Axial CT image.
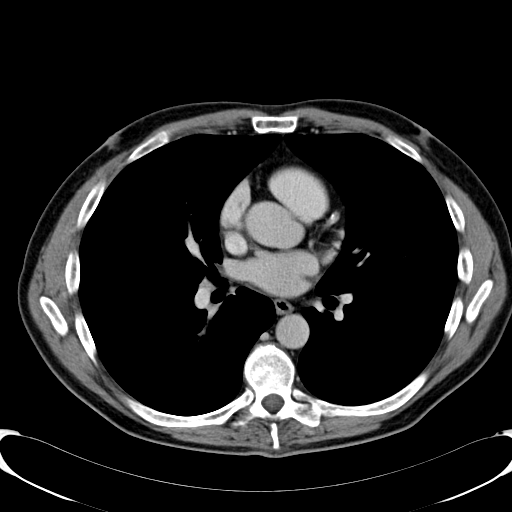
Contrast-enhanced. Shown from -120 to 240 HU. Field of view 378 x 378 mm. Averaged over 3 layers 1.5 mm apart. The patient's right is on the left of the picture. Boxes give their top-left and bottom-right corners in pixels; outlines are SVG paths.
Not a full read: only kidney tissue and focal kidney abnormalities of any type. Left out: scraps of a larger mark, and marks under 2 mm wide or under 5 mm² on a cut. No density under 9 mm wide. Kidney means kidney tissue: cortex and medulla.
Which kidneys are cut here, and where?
This slice is roughly 14 cm above the level of the kidney and shows no kidney.
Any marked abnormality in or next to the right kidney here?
No.
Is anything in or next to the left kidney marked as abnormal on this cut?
No.